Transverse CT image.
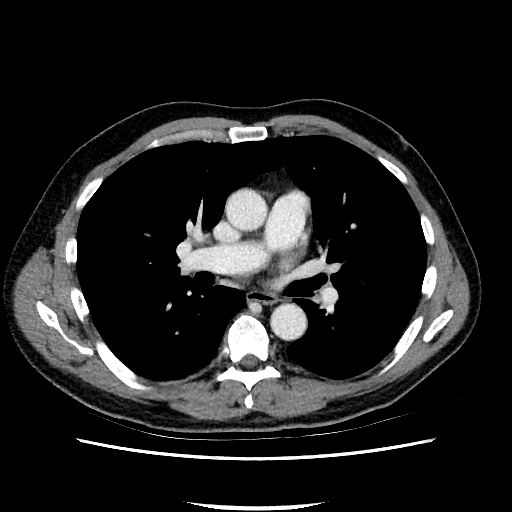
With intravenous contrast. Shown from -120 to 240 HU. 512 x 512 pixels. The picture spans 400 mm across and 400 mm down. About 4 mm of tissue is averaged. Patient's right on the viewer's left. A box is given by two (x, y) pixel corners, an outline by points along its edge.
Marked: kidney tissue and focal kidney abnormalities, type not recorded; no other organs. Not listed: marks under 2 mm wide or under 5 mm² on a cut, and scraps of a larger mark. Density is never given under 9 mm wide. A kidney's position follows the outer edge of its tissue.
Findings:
The slice lies above the level of the kidneys, by roughly 14 cm; no kidney tissue is cut.